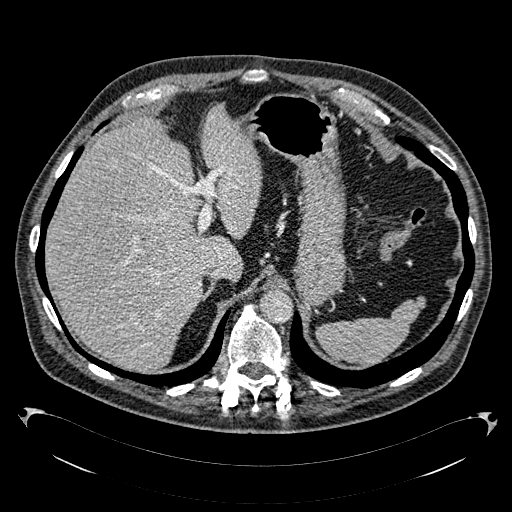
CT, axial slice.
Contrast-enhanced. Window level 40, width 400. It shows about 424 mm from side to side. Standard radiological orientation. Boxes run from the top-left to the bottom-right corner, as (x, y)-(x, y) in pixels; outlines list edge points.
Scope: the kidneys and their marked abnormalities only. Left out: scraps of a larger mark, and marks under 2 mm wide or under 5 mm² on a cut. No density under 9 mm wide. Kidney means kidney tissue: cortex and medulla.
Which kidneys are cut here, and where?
This slice is about 3 cm above the level of the kidney and shows no kidney.
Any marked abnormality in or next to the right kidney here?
No.
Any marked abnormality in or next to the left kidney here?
No.